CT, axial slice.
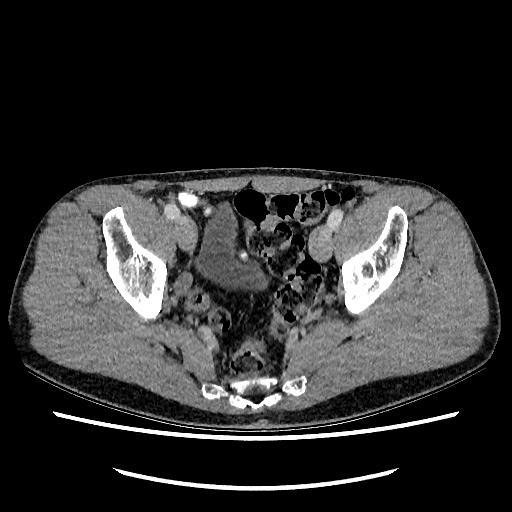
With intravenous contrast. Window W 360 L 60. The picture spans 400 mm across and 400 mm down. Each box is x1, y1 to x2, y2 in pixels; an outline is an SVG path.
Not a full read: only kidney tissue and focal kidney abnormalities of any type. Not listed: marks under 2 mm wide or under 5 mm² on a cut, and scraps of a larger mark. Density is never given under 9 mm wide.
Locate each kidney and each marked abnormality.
No kidney is on this slice, which lies about 15 cm below the level of the kidneys.